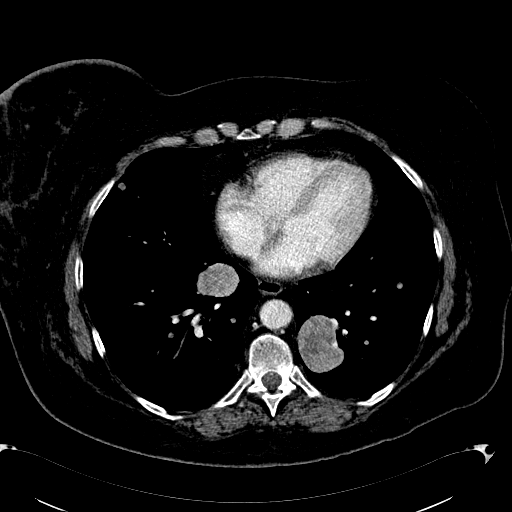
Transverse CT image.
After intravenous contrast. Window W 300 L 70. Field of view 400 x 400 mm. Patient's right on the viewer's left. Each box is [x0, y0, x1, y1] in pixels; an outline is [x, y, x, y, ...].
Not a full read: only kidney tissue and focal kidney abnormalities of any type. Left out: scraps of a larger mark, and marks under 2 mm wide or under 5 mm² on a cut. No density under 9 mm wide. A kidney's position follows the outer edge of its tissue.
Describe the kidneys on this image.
The slice lies above the level of the kidneys, by roughly 7 cm; no kidney tissue is cut.